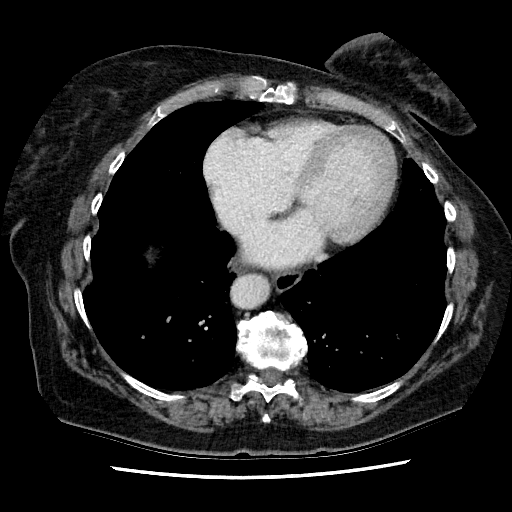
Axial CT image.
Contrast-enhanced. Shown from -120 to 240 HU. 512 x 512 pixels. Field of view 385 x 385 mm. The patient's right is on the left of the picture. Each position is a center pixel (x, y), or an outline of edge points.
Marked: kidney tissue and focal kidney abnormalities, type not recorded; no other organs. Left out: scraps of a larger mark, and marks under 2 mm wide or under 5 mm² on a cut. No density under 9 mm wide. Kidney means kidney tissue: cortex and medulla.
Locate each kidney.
This slice is less than 3 cm above the level of the kidneys and shows no kidney.
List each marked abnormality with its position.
None.